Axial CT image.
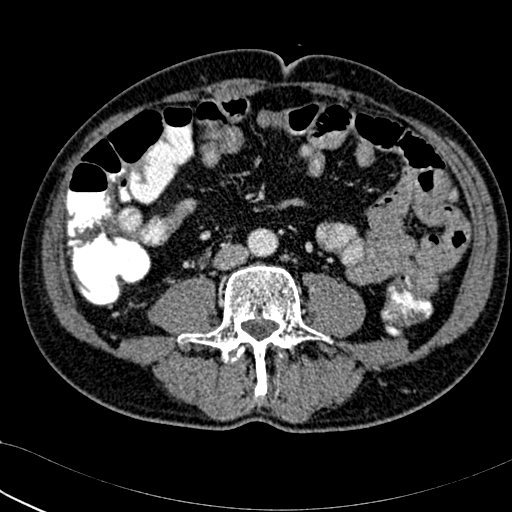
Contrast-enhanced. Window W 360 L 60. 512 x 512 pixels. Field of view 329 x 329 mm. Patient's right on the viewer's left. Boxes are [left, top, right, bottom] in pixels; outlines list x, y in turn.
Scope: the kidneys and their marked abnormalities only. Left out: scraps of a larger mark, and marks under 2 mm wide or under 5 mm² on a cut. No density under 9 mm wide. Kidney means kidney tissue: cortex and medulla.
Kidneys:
This slice is less than 3 cm below the level of the kidney and shows no kidney.